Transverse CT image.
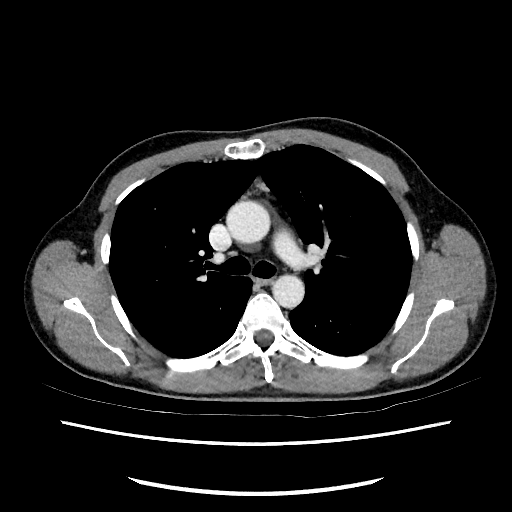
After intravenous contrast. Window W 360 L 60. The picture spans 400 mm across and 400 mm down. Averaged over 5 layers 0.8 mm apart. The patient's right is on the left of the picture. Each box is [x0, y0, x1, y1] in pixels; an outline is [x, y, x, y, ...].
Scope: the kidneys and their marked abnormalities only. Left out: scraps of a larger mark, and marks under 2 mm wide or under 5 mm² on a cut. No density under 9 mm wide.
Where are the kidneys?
The slice lies above the level of the kidneys, by about 19 cm; no kidney tissue is cut.
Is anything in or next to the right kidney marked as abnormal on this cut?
No.
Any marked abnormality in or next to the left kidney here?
No.